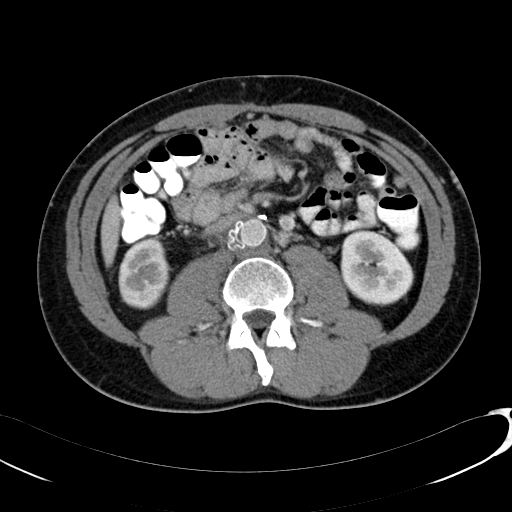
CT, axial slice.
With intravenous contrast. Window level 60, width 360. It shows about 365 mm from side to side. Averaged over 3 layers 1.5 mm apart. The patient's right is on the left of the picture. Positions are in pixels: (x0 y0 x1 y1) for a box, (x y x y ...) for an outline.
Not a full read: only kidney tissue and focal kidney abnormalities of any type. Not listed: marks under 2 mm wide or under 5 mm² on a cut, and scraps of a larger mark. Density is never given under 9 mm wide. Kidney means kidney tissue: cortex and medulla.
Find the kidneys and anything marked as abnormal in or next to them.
Right kidney (117 238 170 311); the slice crosses its lower pole. Left kidney tissue: (340 229 414 306), cut through its lower pole.
No focal abnormality is marked in either kidney on this image.